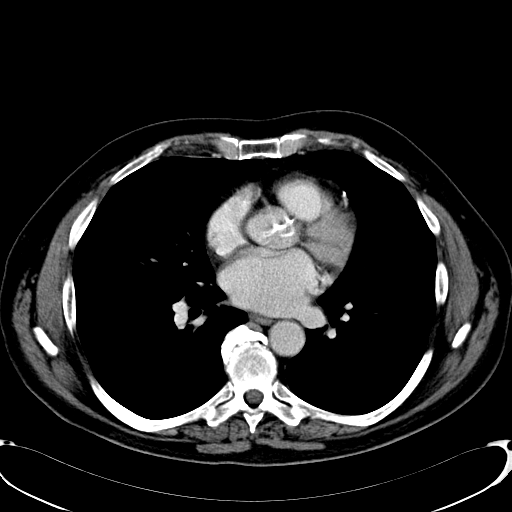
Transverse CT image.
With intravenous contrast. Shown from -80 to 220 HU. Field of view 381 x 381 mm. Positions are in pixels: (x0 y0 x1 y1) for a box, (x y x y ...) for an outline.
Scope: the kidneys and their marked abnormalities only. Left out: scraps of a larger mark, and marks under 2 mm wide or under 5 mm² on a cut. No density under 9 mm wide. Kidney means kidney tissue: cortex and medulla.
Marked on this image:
This slice is about 14 cm above the level of the kidneys and shows no kidney.